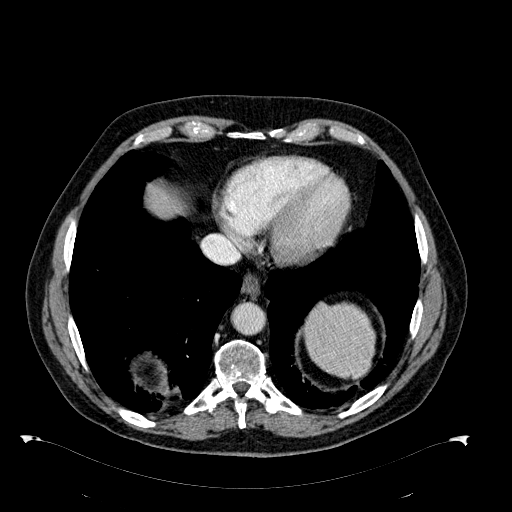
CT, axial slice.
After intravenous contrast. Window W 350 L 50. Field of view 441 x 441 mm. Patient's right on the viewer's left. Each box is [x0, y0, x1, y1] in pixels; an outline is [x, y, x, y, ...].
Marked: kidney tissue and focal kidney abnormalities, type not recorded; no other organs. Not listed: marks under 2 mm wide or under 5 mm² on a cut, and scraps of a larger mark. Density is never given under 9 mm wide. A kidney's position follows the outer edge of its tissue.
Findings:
No kidney is on this slice, which lies about 4 cm above the level of the kidneys.